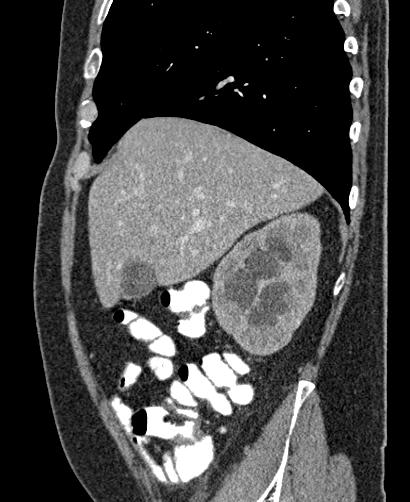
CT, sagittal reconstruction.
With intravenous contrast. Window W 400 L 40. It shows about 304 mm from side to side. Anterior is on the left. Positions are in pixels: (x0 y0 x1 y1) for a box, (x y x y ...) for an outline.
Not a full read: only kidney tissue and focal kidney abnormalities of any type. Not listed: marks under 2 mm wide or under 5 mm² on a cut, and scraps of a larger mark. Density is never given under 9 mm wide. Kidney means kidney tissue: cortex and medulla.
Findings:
Right kidney tissue: outline (293 214 309 215 314 218 321 226 321 257 317 266 315 300 311 304 309 311 304 315 300 324 292 333 288 342 284 346 268 355 252 355 243 349 237 341 227 331 223 329 217 319 216 312 212 303 212 290 215 270 224 257 233 249 239 241 249 233 257 231 272 220 283 217 285 215).
No focal abnormality is marked in the right kidney on this image.